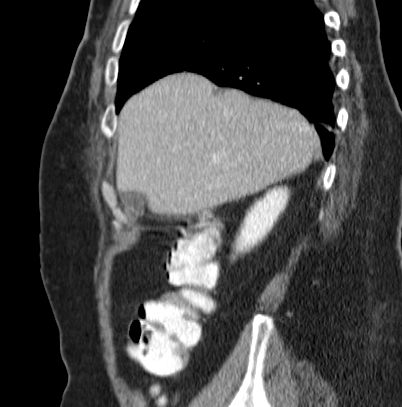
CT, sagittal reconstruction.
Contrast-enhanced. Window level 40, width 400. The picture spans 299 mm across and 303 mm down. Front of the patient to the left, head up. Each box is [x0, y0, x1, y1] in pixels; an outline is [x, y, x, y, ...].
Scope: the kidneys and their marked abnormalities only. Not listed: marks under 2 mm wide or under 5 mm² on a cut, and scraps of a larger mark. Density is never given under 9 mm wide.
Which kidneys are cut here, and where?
Right kidney tissue: [235, 187, 290, 252].
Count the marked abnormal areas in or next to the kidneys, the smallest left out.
None.
No focal abnormality is marked in the right kidney on this image.